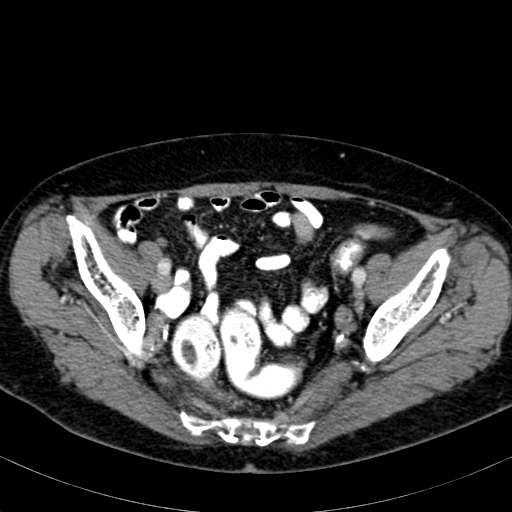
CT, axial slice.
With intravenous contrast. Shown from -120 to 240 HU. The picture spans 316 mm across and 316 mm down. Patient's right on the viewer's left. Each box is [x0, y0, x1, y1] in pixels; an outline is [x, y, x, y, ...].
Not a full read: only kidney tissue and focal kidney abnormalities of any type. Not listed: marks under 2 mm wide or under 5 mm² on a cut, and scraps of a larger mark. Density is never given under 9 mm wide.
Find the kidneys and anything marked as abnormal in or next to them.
The slice lies below the level of the kidneys, by about 12 cm; no kidney tissue is cut.